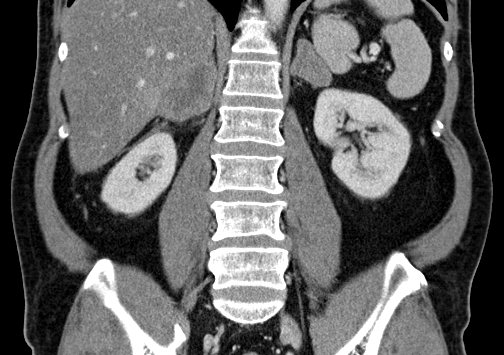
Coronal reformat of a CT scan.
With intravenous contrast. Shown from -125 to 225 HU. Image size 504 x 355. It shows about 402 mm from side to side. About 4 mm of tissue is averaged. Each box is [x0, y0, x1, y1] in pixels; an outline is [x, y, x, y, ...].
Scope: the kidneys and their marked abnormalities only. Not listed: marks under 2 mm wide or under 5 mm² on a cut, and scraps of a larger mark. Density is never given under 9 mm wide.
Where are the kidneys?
Right kidney [101, 131, 179, 217]. Left kidney [312, 87, 412, 201].
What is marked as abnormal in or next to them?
No focal abnormality is recorded in either kidney on this cut.